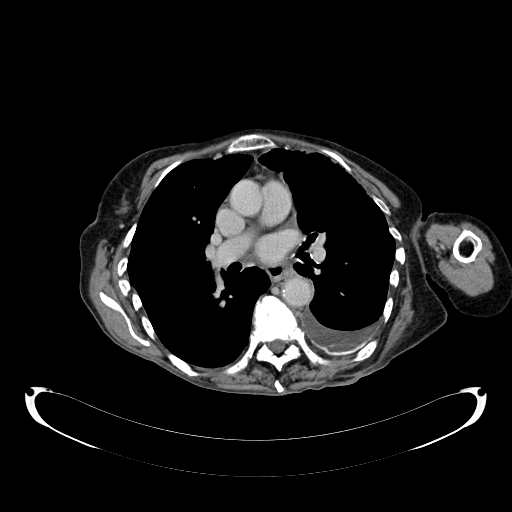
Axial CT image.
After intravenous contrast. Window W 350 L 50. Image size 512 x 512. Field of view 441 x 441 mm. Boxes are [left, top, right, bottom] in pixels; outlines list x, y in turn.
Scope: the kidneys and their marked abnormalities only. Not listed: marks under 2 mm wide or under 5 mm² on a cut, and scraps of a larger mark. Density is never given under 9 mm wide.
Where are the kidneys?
This slice is roughly 11 cm above the level of the kidneys and shows no kidney.
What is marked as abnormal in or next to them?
None.